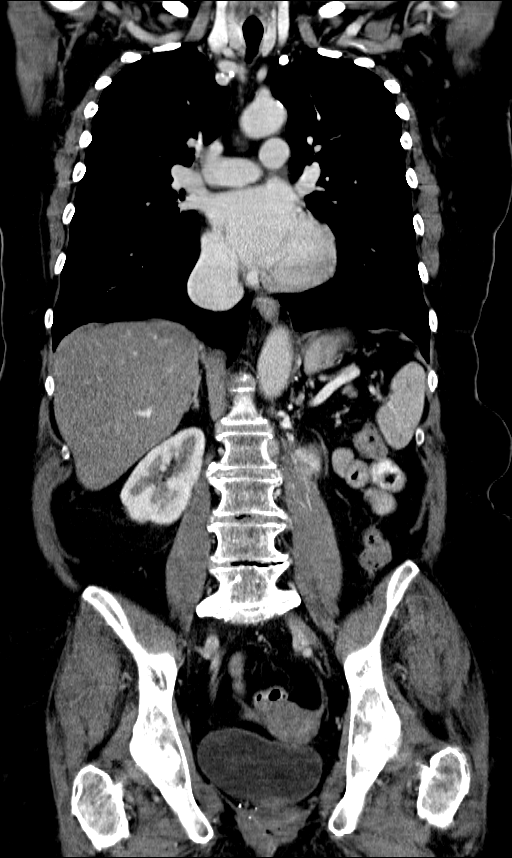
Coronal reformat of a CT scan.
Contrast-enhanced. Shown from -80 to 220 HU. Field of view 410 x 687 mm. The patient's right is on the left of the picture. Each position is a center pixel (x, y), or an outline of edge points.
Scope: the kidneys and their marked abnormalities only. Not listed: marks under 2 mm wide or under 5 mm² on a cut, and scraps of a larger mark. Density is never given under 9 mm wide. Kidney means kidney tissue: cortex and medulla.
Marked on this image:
Right kidney tissue: outline (191, 427) (198, 427) (205, 436) (204, 458) (199, 473) (199, 478) (179, 515) (169, 523) (159, 523) (151, 520) (137, 520) (134, 517) (128, 515) (124, 502) (123, 489) (124, 485) (130, 476) (143, 459) (156, 446) (159, 446) (180, 431). No left kidney on this image.
No focal abnormality is marked in the right kidney on this image.